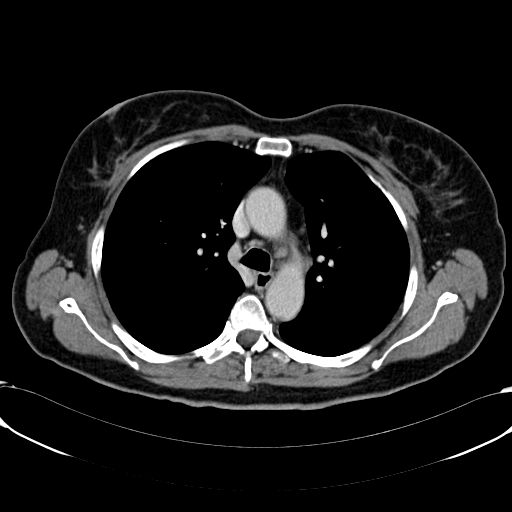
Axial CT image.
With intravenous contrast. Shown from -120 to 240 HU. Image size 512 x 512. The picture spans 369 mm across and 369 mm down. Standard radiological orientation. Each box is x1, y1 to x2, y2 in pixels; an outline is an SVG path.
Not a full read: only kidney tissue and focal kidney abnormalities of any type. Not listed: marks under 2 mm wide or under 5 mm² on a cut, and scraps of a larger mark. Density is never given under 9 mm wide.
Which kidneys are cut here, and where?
This slice is about 17 cm above the level of the kidneys and shows no kidney.
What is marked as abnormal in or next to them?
None.